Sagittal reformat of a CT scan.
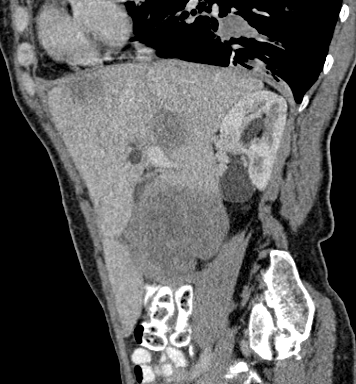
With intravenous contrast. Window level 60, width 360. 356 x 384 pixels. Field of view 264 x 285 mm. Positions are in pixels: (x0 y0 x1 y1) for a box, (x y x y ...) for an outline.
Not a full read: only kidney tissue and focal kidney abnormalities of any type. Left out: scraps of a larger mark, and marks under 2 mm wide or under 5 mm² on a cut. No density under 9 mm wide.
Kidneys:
The right renal parenchyma is at (218 89 288 192).
No focal abnormality is marked in the right kidney on this image.